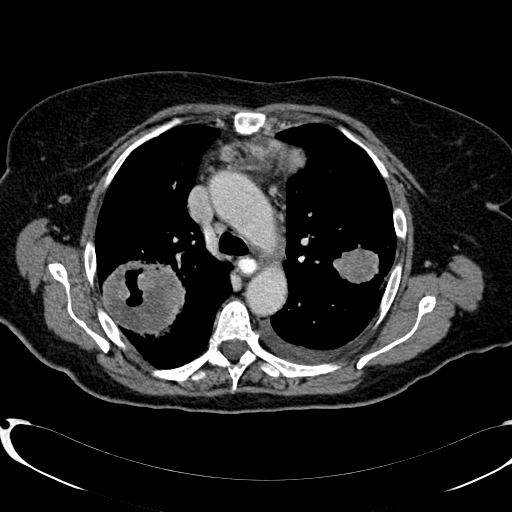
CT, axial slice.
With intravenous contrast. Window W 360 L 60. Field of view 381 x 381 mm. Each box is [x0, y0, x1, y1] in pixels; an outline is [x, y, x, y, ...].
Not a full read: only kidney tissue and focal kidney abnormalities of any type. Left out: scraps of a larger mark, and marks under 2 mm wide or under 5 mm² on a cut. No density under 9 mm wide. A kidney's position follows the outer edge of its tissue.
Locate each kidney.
The slice lies above the level of the kidneys, by about 17 cm; no kidney tissue is cut.
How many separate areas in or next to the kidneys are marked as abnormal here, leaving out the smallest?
None.